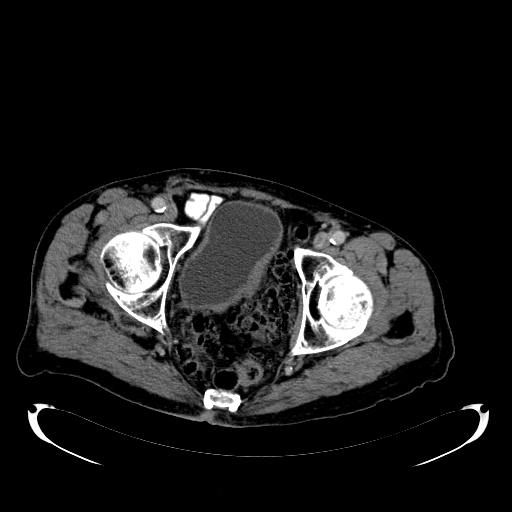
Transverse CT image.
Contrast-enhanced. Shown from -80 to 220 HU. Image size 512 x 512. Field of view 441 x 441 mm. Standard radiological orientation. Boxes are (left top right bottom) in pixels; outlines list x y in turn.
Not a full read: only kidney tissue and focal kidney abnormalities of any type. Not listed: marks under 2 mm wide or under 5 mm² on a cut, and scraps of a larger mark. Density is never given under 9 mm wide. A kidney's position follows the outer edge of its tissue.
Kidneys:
No kidney is on this slice, which lies about 12 cm below the level of the kidneys.